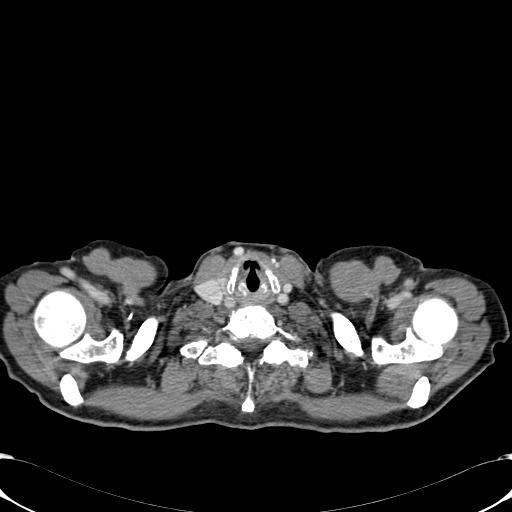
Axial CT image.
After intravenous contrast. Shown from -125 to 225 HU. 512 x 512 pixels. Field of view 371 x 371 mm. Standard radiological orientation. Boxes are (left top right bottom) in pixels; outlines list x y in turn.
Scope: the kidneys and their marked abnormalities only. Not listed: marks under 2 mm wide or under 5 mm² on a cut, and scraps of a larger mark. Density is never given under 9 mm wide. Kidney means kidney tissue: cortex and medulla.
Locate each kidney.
No kidney is on this slice, which lies about 30 cm above the level of the kidneys.
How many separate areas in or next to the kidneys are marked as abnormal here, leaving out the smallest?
None.